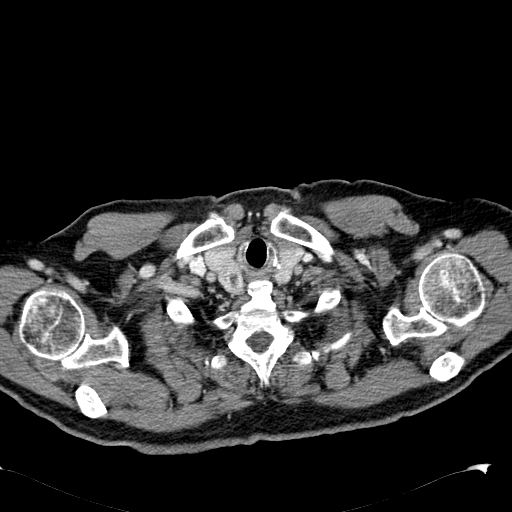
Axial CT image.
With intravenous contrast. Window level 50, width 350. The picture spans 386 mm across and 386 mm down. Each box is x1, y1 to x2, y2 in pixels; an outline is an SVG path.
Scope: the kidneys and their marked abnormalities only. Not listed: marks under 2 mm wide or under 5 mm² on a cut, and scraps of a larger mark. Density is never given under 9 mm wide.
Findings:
No kidney is on this slice, which lies about 31 cm above the level of the kidney.